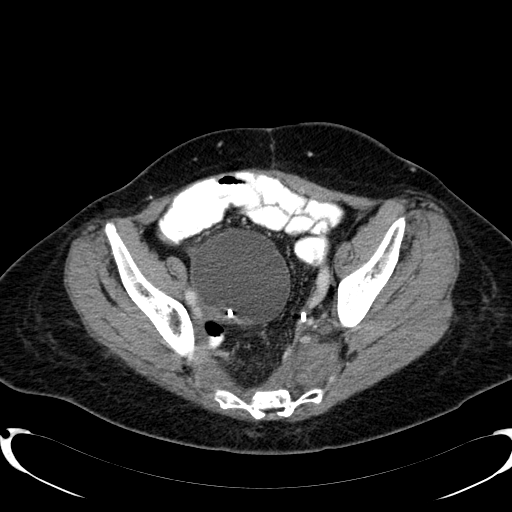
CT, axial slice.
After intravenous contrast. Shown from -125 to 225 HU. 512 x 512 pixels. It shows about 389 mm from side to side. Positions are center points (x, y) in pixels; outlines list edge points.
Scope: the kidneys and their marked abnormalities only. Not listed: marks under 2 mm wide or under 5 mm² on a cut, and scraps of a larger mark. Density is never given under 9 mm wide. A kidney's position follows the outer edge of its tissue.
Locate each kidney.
No kidney is on this slice, which lies about 12 cm below the level of the kidneys.
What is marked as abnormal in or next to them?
None.